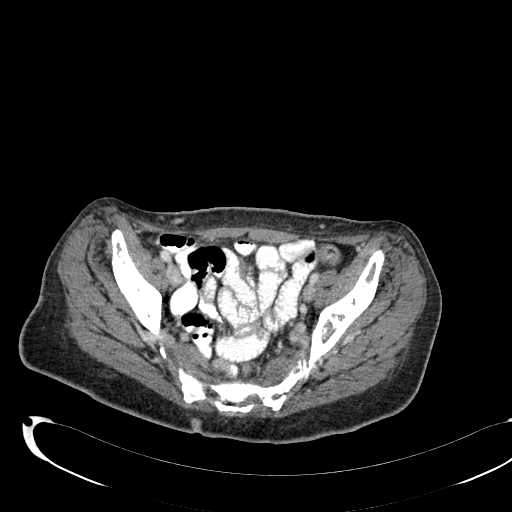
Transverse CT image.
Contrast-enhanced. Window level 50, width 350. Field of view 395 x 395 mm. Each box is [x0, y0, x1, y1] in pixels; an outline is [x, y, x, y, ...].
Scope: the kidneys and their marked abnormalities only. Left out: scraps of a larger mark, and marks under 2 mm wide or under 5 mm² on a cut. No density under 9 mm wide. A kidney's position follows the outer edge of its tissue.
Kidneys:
No kidney is on this slice, which lies roughly 8 cm below the level of the kidneys.